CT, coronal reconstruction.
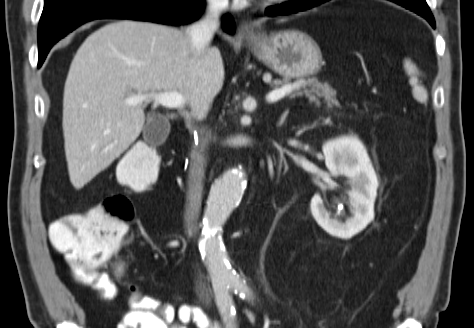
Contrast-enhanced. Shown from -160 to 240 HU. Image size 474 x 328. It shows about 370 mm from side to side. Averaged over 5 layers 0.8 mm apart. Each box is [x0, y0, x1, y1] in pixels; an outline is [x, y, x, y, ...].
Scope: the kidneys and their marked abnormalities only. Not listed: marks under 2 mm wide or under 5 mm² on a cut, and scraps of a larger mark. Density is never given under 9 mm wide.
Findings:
No right kidney on this image. Left kidney [308, 133, 380, 242].
No focal abnormality is recorded in the left kidney on this cut.